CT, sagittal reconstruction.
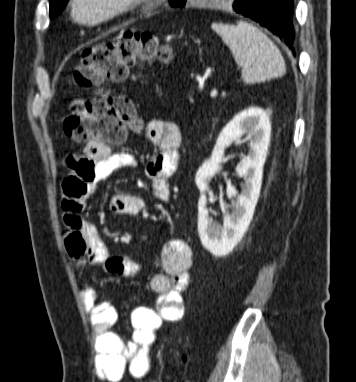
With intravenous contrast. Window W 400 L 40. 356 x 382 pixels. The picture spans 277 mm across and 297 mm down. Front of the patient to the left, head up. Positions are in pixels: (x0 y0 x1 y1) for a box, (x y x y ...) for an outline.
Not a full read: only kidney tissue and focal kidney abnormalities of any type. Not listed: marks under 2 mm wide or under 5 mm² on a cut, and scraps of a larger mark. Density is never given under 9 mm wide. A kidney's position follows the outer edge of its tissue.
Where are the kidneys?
Left kidney tissue: outline (249 106 259 106 265 110 267 108 272 110 271 139 263 167 262 186 256 209 254 212 254 216 244 236 231 253 224 257 216 258 202 245 198 234 198 202 201 192 195 184 195 173 199 166 213 153 213 148 217 137 225 125 233 118 233 116 237 112).
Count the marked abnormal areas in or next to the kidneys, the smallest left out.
None.
No abnormality is recorded in the left kidney on this cut.